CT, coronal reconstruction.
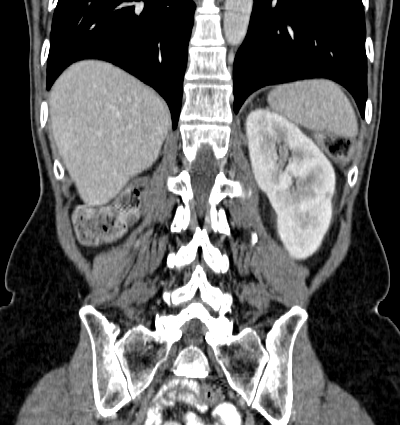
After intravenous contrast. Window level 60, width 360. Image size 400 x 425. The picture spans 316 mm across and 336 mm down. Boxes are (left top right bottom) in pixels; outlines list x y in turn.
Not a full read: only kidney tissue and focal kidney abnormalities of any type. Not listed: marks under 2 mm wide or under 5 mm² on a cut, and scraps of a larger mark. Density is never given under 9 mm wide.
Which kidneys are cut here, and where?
The right renal fossa holds no kidney. Left kidney tissue: (244 106 337 260).
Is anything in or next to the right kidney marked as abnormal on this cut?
No.
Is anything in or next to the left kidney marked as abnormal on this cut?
Yes. Abnormality of the left kidney, lateral part, 6 mm, at (324 191 332 200).